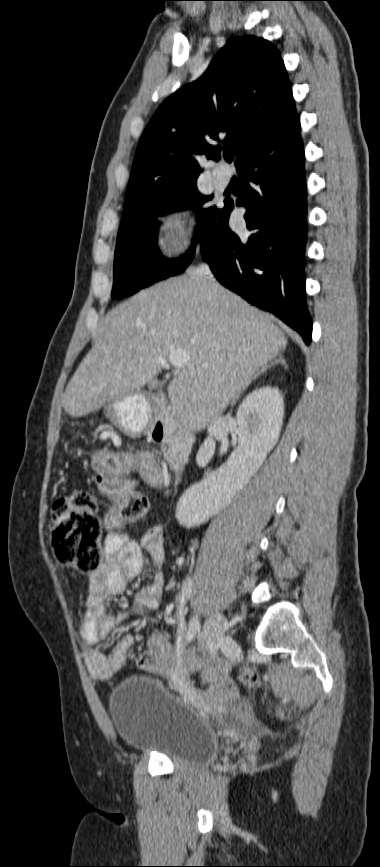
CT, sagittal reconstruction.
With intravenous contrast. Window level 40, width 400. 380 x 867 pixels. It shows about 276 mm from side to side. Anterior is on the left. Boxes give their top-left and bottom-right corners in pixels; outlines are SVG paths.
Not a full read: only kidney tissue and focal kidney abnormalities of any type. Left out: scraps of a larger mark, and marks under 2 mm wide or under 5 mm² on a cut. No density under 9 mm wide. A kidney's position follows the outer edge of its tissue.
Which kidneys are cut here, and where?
Right kidney tissue: x1=174 y1=382 x2=287 y2=531.
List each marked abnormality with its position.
The right kidney shows no marked focal abnormality here.